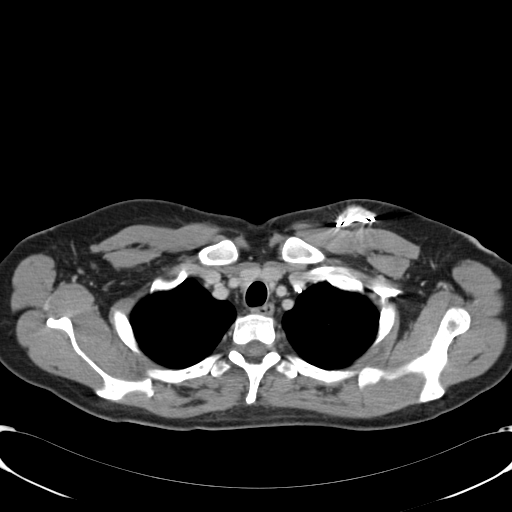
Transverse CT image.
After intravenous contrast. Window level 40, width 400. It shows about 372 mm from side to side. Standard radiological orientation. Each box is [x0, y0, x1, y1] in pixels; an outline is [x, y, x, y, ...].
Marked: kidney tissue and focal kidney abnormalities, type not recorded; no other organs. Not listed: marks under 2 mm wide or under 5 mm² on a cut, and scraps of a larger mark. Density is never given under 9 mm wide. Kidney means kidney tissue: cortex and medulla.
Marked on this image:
This slice is roughly 20 cm above the level of the kidneys and shows no kidney.